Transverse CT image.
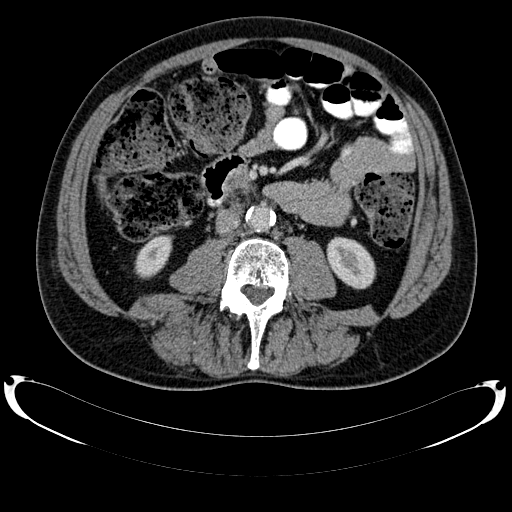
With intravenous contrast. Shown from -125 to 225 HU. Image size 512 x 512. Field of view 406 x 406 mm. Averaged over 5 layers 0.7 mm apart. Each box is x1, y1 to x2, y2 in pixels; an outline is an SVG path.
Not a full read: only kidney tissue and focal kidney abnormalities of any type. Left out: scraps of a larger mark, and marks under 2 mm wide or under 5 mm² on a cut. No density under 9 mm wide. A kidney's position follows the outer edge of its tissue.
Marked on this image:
The right renal parenchyma is at x1=135 y1=234 x2=173 y2=279, at the level of its lower third. Left kidney tissue: x1=326 y1=236 x2=377 y2=291, cut through its lower third.
No focal abnormality is marked in either kidney on this image.